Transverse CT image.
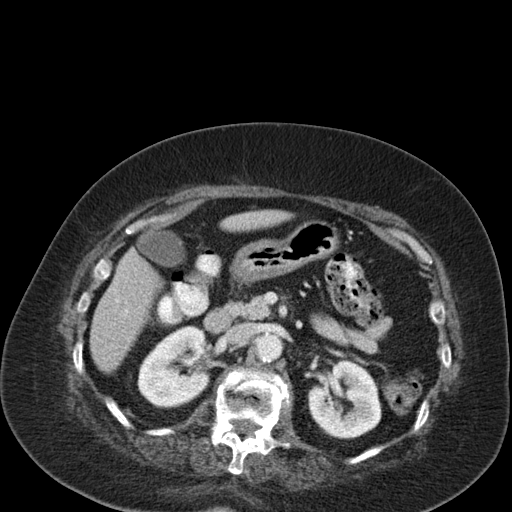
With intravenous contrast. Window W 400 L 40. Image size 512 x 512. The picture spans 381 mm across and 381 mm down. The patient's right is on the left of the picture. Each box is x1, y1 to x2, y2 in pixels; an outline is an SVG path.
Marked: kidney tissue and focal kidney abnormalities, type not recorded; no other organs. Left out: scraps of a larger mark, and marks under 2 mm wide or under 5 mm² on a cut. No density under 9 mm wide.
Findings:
Right kidney tissue: x1=136 y1=325 x2=212 y2=409. The left renal parenchyma is at x1=307 y1=359 x2=382 y2=440.
No focal abnormality is marked in either kidney on this image.